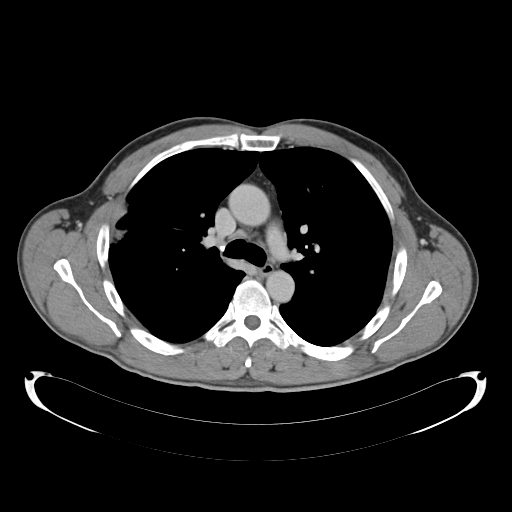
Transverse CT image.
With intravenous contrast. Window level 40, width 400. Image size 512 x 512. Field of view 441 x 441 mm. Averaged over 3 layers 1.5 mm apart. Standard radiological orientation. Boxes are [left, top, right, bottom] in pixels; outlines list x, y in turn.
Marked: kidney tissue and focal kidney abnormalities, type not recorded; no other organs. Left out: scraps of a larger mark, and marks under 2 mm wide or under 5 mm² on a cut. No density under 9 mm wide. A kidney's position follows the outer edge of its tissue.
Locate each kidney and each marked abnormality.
This slice is about 19 cm above the level of the kidneys and shows no kidney.